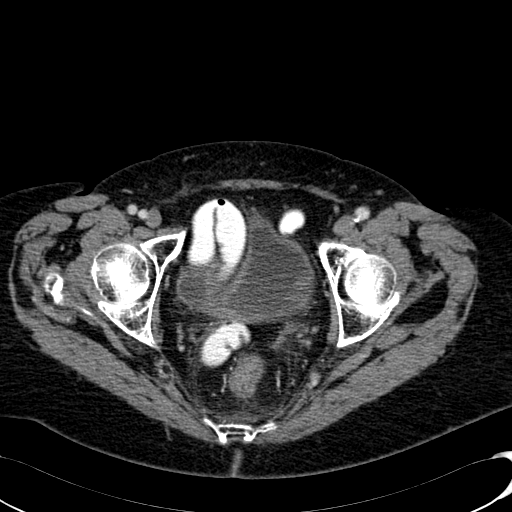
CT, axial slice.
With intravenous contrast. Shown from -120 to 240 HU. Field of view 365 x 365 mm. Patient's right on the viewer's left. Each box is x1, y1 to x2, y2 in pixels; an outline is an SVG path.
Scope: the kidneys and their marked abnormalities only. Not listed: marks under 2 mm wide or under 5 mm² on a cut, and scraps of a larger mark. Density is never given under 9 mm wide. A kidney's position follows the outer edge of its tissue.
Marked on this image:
No kidney is on this slice, which lies roughly 13 cm below the level of the kidneys.